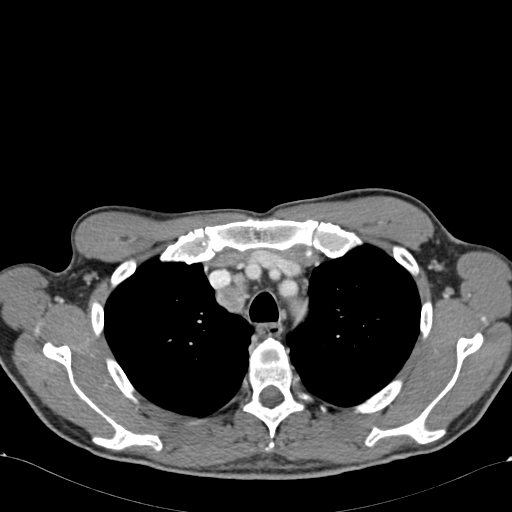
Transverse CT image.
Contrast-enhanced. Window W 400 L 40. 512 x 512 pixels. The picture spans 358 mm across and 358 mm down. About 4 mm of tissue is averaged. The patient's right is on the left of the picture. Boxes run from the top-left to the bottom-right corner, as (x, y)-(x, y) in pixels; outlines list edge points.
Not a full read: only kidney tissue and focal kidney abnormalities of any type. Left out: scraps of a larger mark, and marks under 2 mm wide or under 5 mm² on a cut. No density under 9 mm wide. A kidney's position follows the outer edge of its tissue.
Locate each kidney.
The slice lies above the level of the kidney, by about 22 cm; no kidney tissue is cut.
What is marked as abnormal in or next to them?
None.